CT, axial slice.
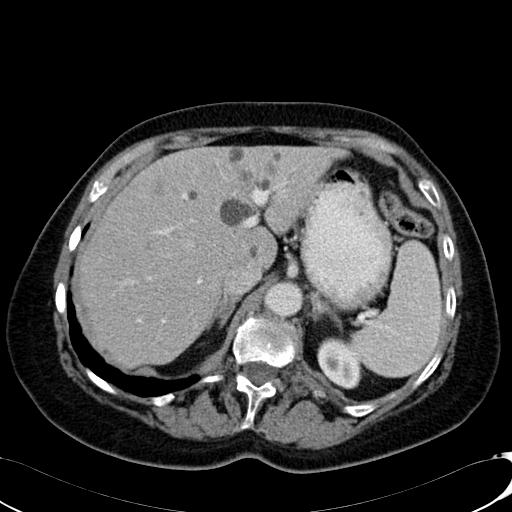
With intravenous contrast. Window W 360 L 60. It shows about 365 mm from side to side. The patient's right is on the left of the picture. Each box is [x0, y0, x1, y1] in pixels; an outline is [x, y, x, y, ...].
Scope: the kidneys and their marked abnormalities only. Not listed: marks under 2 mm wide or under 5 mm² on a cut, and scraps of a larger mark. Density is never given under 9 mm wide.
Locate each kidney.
The right kidney ends at about this level. Left kidney [316, 337, 363, 391], cut through its upper pole.
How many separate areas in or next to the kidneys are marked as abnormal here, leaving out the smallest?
None.
No focal abnormality is marked in the left kidney on this image.